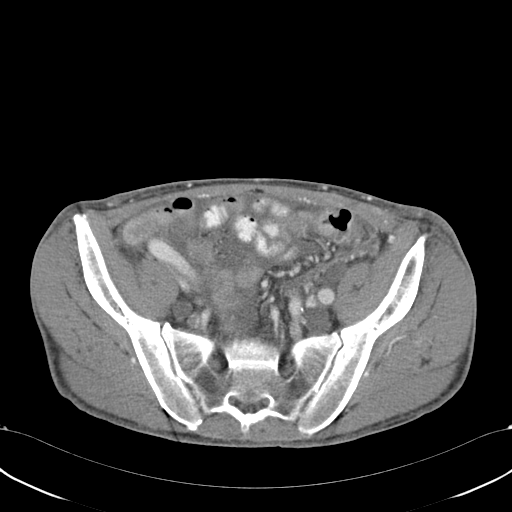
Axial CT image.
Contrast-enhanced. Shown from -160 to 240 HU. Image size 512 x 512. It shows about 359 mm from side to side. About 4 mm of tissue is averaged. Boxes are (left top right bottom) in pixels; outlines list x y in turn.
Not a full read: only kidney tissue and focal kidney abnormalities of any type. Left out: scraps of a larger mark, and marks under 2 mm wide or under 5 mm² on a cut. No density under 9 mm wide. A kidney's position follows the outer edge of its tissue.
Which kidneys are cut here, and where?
This slice is roughly 8 cm below the level of the kidney and shows no kidney.
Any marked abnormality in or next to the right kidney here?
No.
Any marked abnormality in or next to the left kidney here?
No.